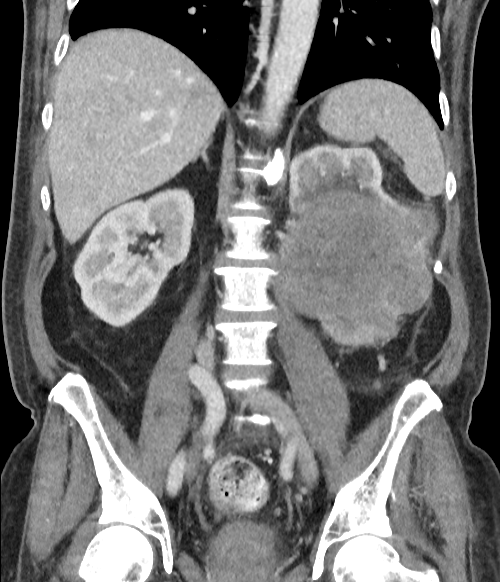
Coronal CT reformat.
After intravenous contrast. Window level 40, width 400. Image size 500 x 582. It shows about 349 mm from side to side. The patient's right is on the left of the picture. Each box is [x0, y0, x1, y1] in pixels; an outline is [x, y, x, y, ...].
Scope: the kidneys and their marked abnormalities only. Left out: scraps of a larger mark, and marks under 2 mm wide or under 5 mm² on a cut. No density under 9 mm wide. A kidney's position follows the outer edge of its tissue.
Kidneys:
Right kidney tissue: outline [168, 190, 186, 191, 191, 196, 194, 204, 194, 225, 192, 228, 191, 248, 189, 253, 180, 265, 174, 267, 169, 272, 168, 276, 163, 281, 154, 302, 138, 318, 123, 327, 117, 327, 109, 324, 97, 316, 83, 300, 80, 286, 74, 275, 74, 264, 77, 257, 85, 246, 90, 234, 99, 223, 99, 221, 110, 211, 123, 204, 134, 201, 145, 202, 156, 194]. Left kidney tissue: outline [321, 144, 332, 144, 344, 148, 362, 147, 374, 150, 379, 158, 382, 168, 383, 187, 386, 192, 396, 202, 390, 203, 384, 200, 376, 199, 356, 192, 325, 193, 321, 196, 323, 197, 322, 199, 312, 200, 306, 204, 302, 204, 300, 206, 303, 212, 302, 213, 289, 215, 290, 173, 292, 163, 298, 154].
Focal lesion of the right kidney, lateral mid portion, 0.5 x 0.3 cm, at [107, 252, 116, 260]. 12.5 x 11.3 cm focal lesion of the left kidney, outline [335, 192, 358, 192, 377, 199, 386, 200, 395, 204, 402, 204, 412, 208, 431, 209, 436, 211, 440, 215, 440, 229, 434, 233, 429, 242, 432, 250, 431, 296, 427, 302, 416, 312, 406, 314, 405, 317, 397, 323, 400, 330, 386, 343, 377, 344, 371, 342, 363, 345, 351, 345, 340, 341, 327, 332, 312, 317, 299, 312, 289, 305, 277, 292, 276, 274, 278, 272, 278, 250, 279, 245, 286, 233, 286, 223, 288, 219, 292, 214, 298, 214, 303, 211, 300, 208, 301, 204, 316, 199, 331, 199, 332, 198, 330, 197, 322, 197, 321, 194]; average density 60 HU.
Impression: two marked focal lesions on this image, the largest 12.5 x 11.3 cm on the left.